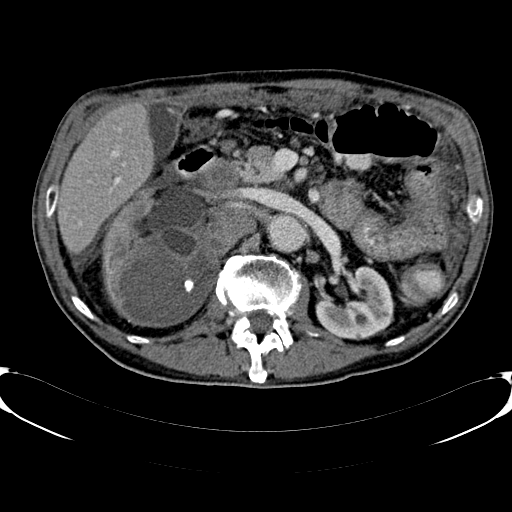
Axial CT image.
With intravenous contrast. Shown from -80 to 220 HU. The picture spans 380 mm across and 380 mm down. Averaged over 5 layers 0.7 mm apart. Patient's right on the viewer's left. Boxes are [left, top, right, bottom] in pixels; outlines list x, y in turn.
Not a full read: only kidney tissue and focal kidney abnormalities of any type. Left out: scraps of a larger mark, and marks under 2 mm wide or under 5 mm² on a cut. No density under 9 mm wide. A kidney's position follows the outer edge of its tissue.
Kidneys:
Right kidney tissue: in two parts, outline [144, 189, 154, 190, 154, 206, 152, 207, 150, 213, 146, 217, 139, 220, 133, 226, 134, 231, 128, 233, 117, 243, 110, 260, 110, 283, 122, 307, 129, 316, 126, 318, 106, 295, 105, 292, 103, 284, 102, 243, 104, 242, 105, 234, 108, 231, 110, 222, 113, 220, 113, 218, 127, 203, 134, 199, 137, 196, 137, 194] and [193, 228, 216, 246]. Left kidney tissue: outline [360, 267, 369, 267, 375, 269, 377, 273, 383, 276, 385, 281, 388, 283, 389, 290, 391, 291, 393, 300, 392, 323, 387, 329, 373, 335, 372, 337, 361, 338, 357, 334, 356, 336, 356, 340, 352, 340, 351, 338, 340, 338, 336, 335, 329, 333, 321, 325, 317, 317, 317, 311, 315, 310, 315, 307, 321, 300, 326, 299, 330, 299, 336, 305, 342, 307, 344, 307, 350, 302, 363, 302, 365, 299, 364, 289, 356, 287, 356, 271], cut through its mid portion.
| Finding | Site and notes | Size | Density | Location |
|---|---|---|---|---|
| lesion, right kidney | - | 86 x 78 mm | mean about 35 HU, darker than the nearby kidney tissue (about 65 HU), partly over 300 HU | outline [130, 232, 138, 232, 145, 235, 160, 235, 177, 253, 183, 256, 189, 255, 202, 241, 213, 241, 218, 245, 220, 256, 219, 271, 204, 304, 192, 316, 187, 317, 179, 324, 164, 328, 149, 328, 136, 325, 127, 318, 129, 315, 122, 308, 110, 284, 110, 259, 117, 242, 127, 233] |
| lesion, left kidney | - | 9 x 7 mm | - | [354, 313, 368, 324] |
| lesion, left kidney | posterior part | 5 x 3 mm | - | [355, 333, 362, 342] |